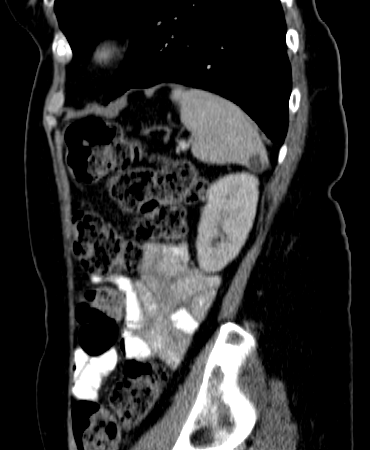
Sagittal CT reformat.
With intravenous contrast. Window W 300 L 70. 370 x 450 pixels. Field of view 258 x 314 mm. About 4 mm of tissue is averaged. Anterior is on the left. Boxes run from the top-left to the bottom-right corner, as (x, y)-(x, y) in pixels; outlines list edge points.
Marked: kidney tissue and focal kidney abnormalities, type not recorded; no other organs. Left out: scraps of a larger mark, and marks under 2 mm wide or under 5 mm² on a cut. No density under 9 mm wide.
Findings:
Left kidney (194, 170)-(261, 275).
No focal abnormality is marked in the left kidney on this image.